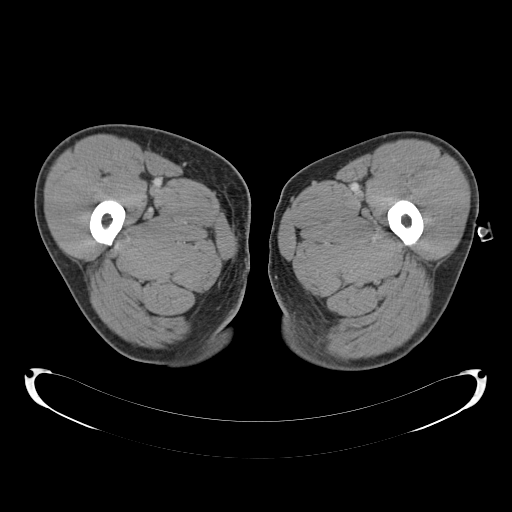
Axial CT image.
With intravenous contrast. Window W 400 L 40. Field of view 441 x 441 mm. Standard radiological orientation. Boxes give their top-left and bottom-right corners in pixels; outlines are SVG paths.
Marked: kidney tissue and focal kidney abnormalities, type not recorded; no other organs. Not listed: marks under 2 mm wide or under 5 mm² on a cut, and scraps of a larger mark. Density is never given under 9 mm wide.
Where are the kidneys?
The slice lies below the level of the kidneys, by about 26 cm; no kidney tissue is cut.
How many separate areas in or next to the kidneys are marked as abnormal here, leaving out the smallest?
None.